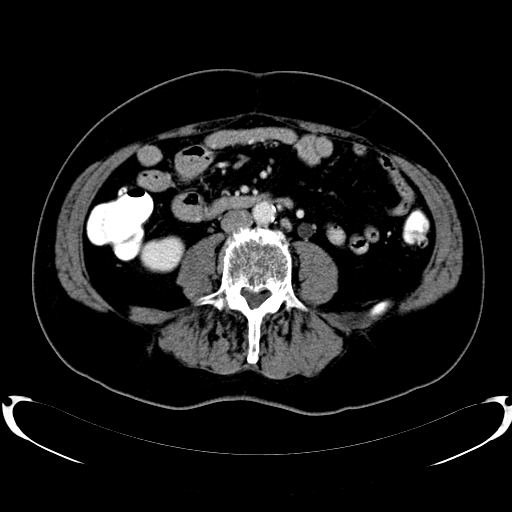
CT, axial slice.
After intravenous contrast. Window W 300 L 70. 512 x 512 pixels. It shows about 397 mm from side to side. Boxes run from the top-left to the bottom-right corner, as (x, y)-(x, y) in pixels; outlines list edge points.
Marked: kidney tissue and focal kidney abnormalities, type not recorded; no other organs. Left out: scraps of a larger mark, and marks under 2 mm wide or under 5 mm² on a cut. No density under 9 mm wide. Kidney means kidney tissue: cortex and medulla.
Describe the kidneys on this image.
Right kidney tissue: (139, 236)-(184, 272), cut through its lower pole. The left kidney ends at about this level.
No lesion is recorded in the right kidney on this cut.